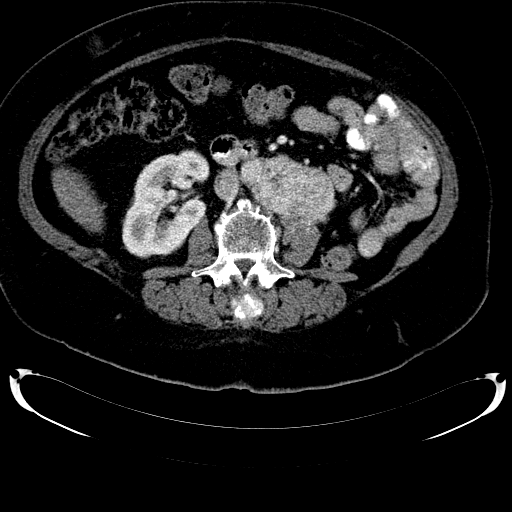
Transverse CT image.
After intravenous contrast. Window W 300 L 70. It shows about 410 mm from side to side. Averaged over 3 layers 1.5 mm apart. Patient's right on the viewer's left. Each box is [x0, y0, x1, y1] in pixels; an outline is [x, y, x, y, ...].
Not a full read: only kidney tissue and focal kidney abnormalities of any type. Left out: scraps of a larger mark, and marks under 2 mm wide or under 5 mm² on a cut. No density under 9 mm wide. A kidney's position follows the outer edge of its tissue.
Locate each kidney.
The right renal parenchyma is at [121, 151, 211, 258]. There is no left kidney.
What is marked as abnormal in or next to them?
None to list on this cut.